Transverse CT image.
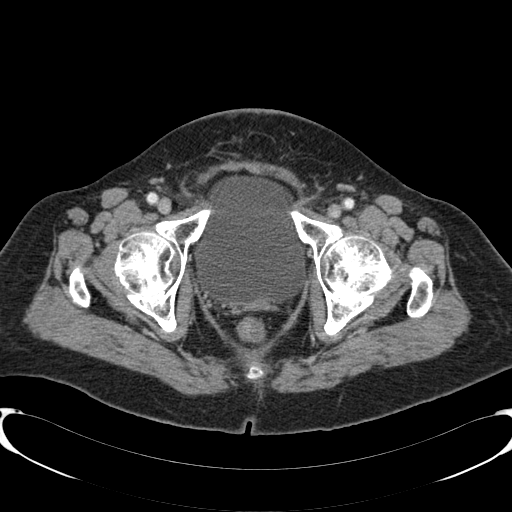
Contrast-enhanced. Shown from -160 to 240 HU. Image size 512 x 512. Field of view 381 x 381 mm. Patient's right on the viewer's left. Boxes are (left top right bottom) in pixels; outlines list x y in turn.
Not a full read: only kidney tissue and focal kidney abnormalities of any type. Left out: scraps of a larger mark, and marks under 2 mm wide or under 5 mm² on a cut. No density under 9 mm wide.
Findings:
No kidney is on this slice, which lies roughly 17 cm below the level of the kidneys.